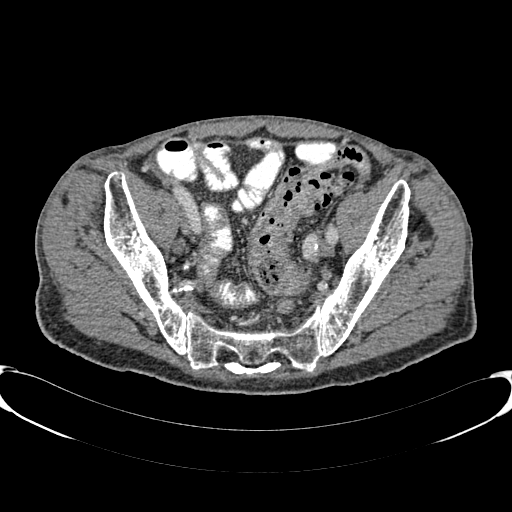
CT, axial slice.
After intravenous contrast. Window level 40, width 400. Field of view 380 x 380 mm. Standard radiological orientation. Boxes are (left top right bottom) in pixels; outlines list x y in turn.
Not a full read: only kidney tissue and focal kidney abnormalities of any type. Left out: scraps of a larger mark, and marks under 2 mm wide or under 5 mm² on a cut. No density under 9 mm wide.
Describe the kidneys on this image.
The slice lies below the level of the kidneys, by about 14 cm; no kidney tissue is cut.